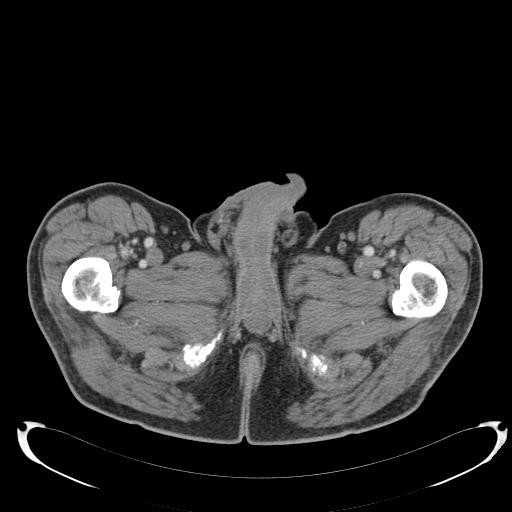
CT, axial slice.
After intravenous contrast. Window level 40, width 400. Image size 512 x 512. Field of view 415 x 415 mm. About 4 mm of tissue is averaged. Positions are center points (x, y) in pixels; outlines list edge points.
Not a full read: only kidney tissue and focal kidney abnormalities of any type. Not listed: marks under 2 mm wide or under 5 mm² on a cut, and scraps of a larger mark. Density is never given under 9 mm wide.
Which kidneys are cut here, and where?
This slice is about 23 cm below the level of the kidneys and shows no kidney.
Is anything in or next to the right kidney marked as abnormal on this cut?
No.
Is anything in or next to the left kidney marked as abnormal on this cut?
No.